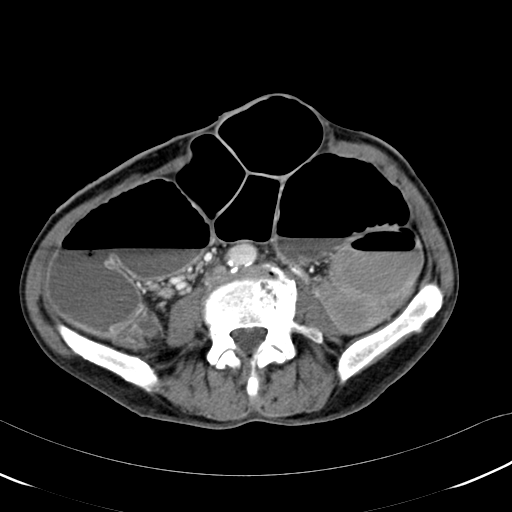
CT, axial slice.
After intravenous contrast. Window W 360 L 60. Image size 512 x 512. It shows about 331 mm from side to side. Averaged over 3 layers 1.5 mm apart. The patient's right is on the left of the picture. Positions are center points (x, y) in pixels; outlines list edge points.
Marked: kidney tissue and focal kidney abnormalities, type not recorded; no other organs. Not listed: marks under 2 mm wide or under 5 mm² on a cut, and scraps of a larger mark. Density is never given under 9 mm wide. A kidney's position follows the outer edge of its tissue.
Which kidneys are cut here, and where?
No kidney is on this slice, which lies about 6 cm below the level of the kidneys.
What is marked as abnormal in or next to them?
None.